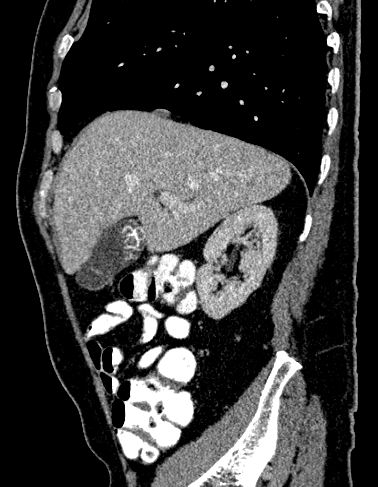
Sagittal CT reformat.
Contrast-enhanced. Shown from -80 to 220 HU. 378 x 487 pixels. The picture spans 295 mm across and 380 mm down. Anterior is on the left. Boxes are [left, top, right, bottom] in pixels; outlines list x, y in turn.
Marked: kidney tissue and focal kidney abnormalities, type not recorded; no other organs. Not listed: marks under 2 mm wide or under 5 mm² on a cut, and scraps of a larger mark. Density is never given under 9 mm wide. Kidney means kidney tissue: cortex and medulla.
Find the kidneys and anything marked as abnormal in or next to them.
Right kidney [194, 203, 280, 322].
No focal abnormality is recorded in the right kidney on this cut.